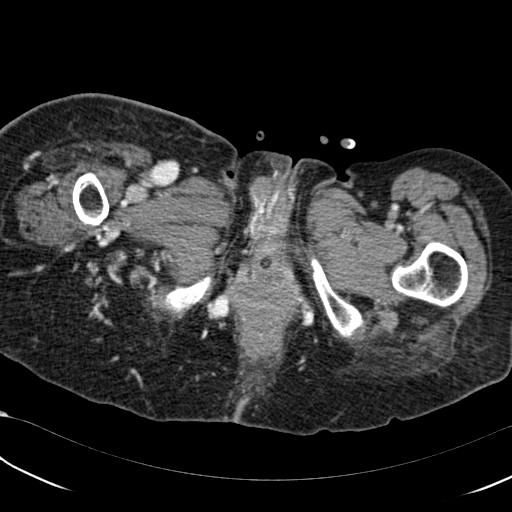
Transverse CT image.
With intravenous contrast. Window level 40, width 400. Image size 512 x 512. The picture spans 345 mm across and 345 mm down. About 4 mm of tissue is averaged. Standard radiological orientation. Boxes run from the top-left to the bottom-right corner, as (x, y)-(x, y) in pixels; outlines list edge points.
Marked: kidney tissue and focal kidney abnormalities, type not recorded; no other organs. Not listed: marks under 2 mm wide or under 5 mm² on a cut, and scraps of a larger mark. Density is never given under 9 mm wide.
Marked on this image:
The slice lies below the level of the kidney, by roughly 24 cm; no kidney tissue is cut.